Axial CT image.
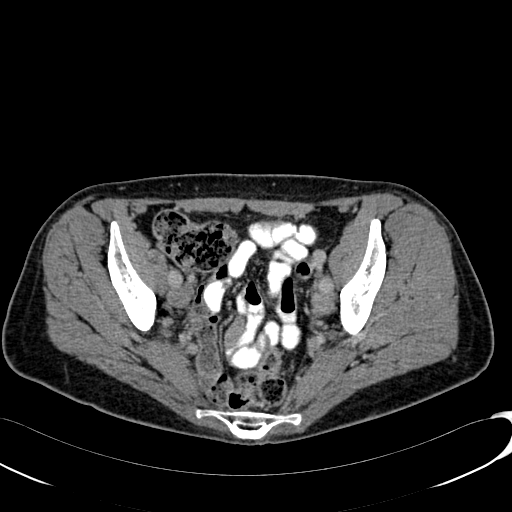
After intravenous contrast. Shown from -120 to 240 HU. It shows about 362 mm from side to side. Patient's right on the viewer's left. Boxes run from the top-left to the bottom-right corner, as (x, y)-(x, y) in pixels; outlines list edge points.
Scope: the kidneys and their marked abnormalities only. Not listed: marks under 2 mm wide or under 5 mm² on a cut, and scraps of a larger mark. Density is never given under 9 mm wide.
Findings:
The slice lies below the level of the kidneys, by about 13 cm; no kidney tissue is cut.